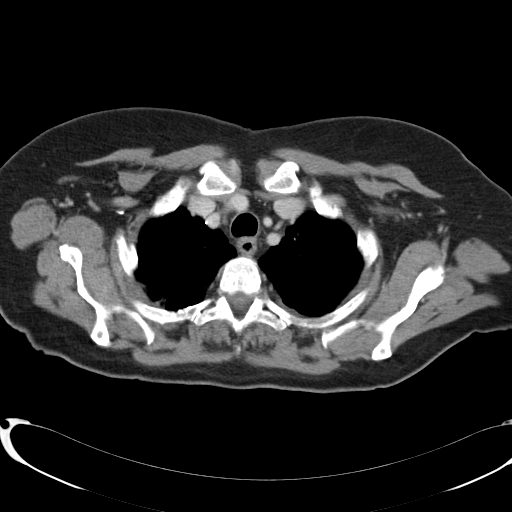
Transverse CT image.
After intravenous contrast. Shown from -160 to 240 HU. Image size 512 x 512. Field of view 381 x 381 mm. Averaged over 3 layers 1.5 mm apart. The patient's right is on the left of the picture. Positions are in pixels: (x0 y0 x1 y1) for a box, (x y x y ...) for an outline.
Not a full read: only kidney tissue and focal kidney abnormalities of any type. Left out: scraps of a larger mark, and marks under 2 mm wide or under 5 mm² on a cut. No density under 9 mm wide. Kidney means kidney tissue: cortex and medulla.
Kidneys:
This slice is about 22 cm above the level of the kidneys and shows no kidney.